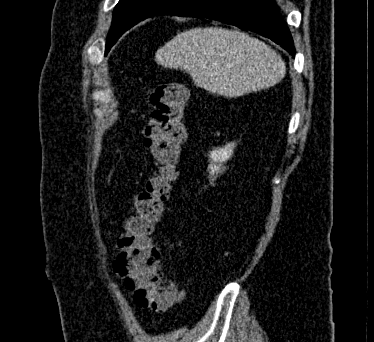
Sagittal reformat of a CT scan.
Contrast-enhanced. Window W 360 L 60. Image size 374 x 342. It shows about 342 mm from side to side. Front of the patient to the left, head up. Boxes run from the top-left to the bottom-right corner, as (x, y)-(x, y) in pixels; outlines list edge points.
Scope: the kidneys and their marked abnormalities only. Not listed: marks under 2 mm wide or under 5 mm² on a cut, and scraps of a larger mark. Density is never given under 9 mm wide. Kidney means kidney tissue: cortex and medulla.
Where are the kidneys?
Left kidney (207, 141)-(237, 177).
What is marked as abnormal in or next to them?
No focal abnormality is marked in the left kidney on this image.